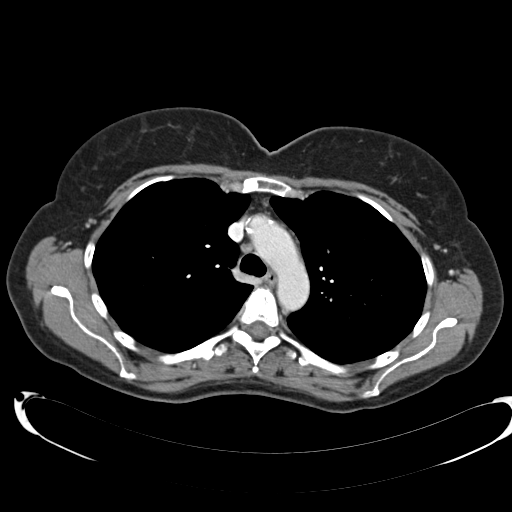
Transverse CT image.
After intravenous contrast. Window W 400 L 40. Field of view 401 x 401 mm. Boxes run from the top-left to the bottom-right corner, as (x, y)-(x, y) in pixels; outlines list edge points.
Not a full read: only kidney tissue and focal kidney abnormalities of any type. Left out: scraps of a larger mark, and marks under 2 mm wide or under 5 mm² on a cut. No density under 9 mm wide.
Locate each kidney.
This slice is roughly 20 cm above the level of the kidneys and shows no kidney.
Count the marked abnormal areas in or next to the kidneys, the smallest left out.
None.